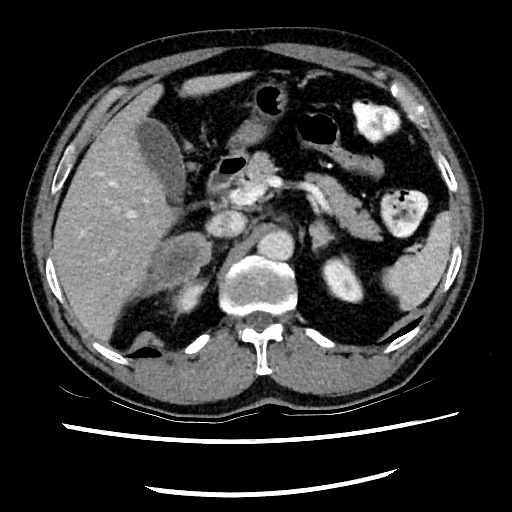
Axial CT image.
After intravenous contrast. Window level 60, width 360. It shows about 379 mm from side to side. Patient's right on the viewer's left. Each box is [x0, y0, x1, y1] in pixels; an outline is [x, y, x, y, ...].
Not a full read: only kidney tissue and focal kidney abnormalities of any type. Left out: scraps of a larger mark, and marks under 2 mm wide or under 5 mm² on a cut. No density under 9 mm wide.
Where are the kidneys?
Right kidney [175, 281, 202, 311]. Left kidney [322, 257, 364, 303]; the slice crosses its upper third.
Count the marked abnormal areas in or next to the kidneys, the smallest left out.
One.
Mass next to the right kidney, 65 x 35 mm, outline [187, 233, 201, 233, 211, 243, 210, 261, 201, 267, 199, 274, 197, 276, 185, 279, 168, 290, 159, 291, 151, 296, 142, 296, 139, 294, 138, 285, 140, 283, 140, 277, 146, 266, 148, 258, 153, 250, 160, 243]; probably adrenal; mean about 50 HU, lower than the kidney tissue beside it (about 85 HU).
No lesion is recorded in the left kidney on this cut.